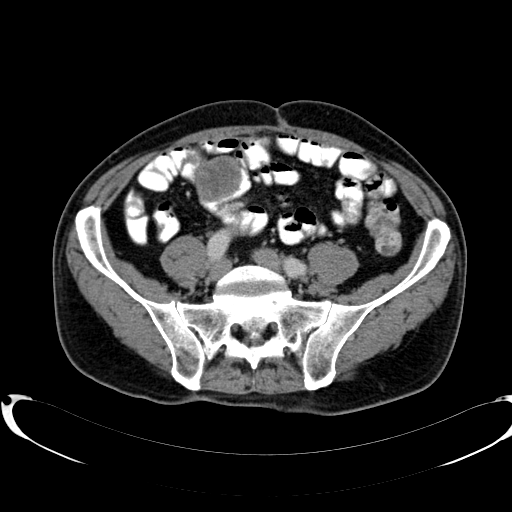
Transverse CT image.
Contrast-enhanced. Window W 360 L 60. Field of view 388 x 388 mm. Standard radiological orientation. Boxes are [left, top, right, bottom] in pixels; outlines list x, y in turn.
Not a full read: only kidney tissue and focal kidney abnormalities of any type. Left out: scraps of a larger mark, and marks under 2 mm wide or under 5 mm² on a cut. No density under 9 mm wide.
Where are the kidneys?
No kidney is on this slice, which lies roughly 5 cm below the level of the kidneys.
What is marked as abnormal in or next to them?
None.